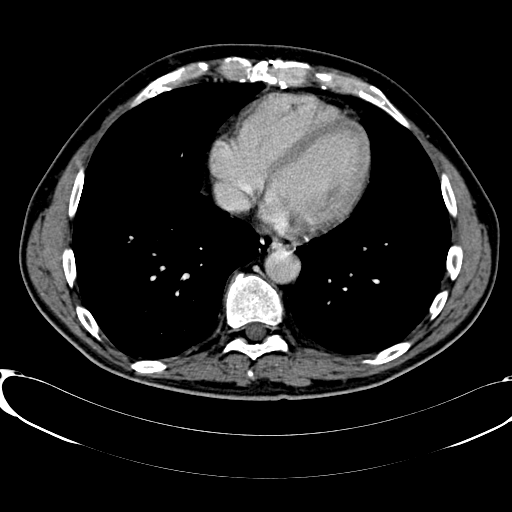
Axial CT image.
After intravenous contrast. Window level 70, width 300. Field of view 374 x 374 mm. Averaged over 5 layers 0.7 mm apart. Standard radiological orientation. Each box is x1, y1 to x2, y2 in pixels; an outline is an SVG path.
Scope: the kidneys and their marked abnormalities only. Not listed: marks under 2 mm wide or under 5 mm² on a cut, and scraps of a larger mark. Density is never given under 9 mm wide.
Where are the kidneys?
This slice is about 8 cm above the level of the kidneys and shows no kidney.
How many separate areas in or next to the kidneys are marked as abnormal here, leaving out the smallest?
None.